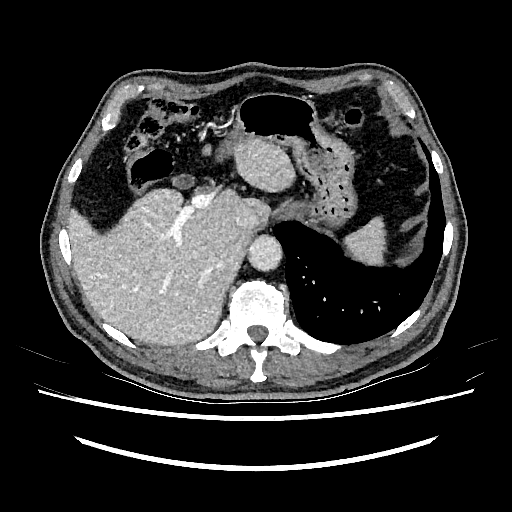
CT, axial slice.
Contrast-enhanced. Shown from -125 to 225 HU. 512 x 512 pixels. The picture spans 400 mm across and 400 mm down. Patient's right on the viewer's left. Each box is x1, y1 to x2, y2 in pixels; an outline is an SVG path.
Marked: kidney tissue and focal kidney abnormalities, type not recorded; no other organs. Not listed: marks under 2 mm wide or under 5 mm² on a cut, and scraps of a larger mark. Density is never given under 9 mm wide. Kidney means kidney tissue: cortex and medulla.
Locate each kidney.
No kidney is on this slice, which lies less than 3 cm above the level of the kidneys.
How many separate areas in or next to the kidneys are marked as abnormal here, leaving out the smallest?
None.